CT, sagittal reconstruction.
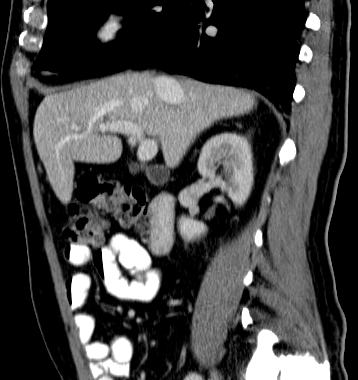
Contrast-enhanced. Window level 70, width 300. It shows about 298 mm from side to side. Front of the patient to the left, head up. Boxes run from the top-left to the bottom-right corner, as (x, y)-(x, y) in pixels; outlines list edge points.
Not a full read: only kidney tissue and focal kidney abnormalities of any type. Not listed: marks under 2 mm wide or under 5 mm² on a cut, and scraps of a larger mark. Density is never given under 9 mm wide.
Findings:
Right kidney tissue: in two parts, outline (182, 216) (188, 216) (195, 219) (201, 224) (206, 226) (207, 232) (204, 234) (201, 234) (194, 240) (184, 239) (179, 230) (179, 225) (178, 224) (178, 220) and outline (223, 132) (235, 132) (238, 135) (246, 137) (251, 143) (254, 167) (253, 183) (251, 194) (247, 202) (241, 206) (237, 206) (233, 203) (228, 196) (228, 191) (225, 188) (221, 187) (221, 184) (228, 184) (230, 180) (226, 176) (226, 171) (220, 163) (215, 162) (213, 164) (215, 175) (217, 177) (220, 177) (220, 183) (201, 175) (197, 168) (198, 159) (205, 143) (211, 137) (214, 137).
No focal abnormality is marked in the right kidney on this image.